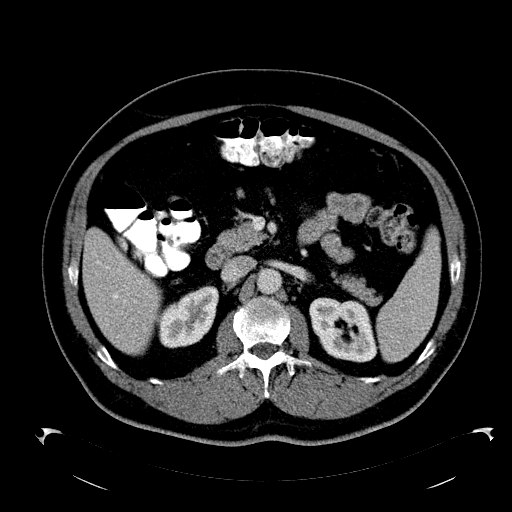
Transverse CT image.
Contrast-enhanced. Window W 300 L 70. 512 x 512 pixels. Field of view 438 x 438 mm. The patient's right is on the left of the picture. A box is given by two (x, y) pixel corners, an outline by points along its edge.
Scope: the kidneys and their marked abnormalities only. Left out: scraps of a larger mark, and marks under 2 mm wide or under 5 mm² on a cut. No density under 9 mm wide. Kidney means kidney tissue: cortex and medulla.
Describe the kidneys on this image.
Right kidney tissue: outline (211, 287) (217, 290) (219, 295) (219, 303) (217, 303) (217, 310) (214, 317) (214, 321) (203, 338) (199, 342) (184, 347) (169, 348) (164, 346) (159, 332) (160, 319) (166, 308) (172, 304) (176, 304) (190, 293) (193, 293) (203, 288), cut through its upper third. Left kidney tissue: outline (320, 298) (328, 298) (331, 299) (329, 301) (330, 301) (336, 301) (342, 305) (350, 302) (357, 302) (365, 308) (370, 318) (371, 332) (375, 342) (375, 354) (369, 361) (360, 363) (343, 360) (343, 358) (338, 358) (326, 350) (321, 342) (320, 337) (315, 331) (313, 331) (313, 326) (309, 313) (309, 307) (316, 300) (315, 299).
No focal abnormality is marked in either kidney on this image.